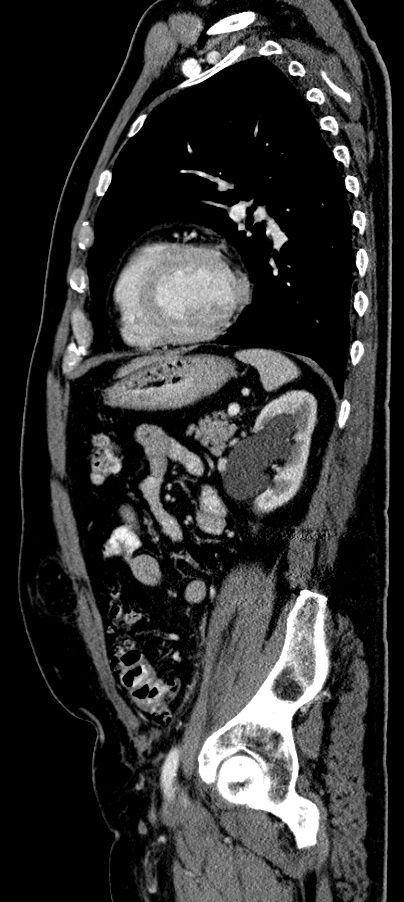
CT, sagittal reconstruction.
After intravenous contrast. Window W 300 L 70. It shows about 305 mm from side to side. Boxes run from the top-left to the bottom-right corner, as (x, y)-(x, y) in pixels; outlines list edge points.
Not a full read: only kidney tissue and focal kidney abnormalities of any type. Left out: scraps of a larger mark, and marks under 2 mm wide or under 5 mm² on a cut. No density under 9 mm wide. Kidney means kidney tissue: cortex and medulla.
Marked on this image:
The left renal parenchyma is at (253, 388)-(319, 514).